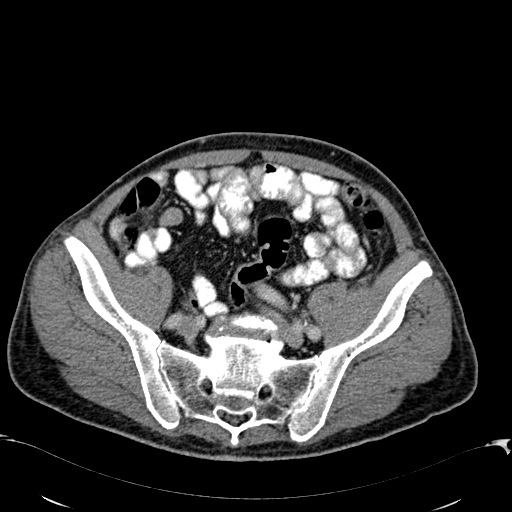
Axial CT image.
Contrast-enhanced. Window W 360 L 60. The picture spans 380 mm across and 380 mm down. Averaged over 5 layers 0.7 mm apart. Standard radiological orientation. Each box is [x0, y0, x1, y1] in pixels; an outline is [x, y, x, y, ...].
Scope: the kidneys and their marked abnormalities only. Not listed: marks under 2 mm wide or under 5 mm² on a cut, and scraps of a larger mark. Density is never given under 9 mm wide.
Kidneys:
The slice lies below the level of the kidneys, by about 3 cm; no kidney tissue is cut.